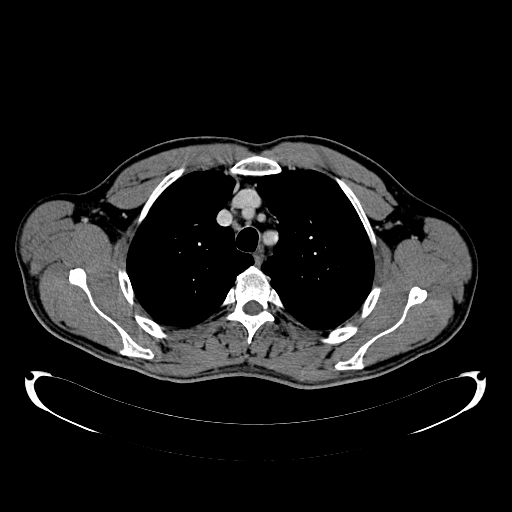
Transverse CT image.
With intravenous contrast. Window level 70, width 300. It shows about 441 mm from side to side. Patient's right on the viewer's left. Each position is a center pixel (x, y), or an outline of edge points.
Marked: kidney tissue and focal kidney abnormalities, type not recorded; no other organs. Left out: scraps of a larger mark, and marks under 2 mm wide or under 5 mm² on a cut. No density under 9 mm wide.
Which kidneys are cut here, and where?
No kidney is on this slice, which lies about 23 cm above the level of the kidneys.
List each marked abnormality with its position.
None.